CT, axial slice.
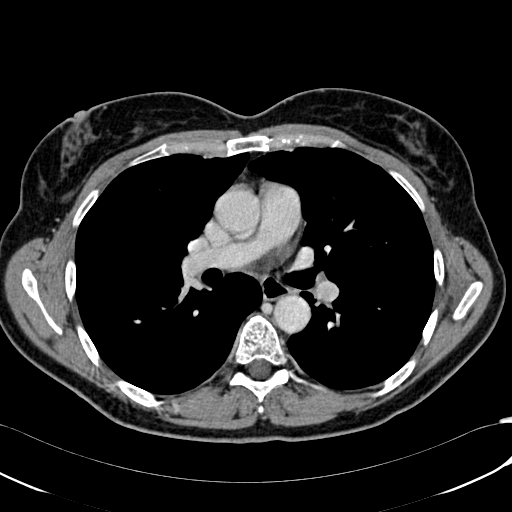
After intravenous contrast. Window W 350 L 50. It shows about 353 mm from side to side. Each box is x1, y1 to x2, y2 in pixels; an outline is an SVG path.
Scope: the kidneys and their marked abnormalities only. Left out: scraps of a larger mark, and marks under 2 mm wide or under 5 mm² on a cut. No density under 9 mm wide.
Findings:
This slice is roughly 14 cm above the level of the kidneys and shows no kidney.